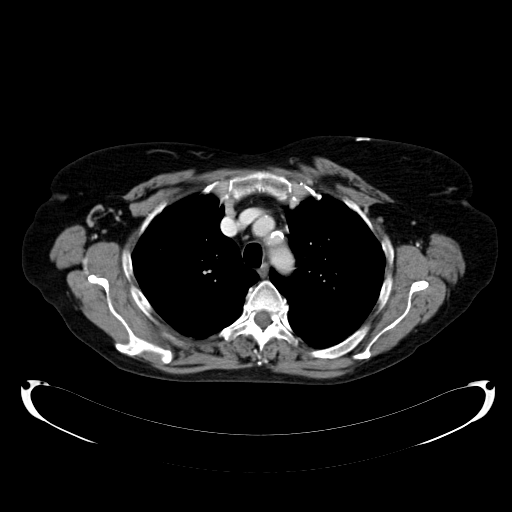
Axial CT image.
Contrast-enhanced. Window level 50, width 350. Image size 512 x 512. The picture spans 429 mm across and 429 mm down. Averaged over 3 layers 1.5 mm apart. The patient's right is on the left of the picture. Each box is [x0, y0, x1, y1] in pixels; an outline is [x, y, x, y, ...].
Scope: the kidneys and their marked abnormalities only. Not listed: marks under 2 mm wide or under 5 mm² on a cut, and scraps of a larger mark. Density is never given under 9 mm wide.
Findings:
This slice is about 19 cm above the level of the kidney and shows no kidney.